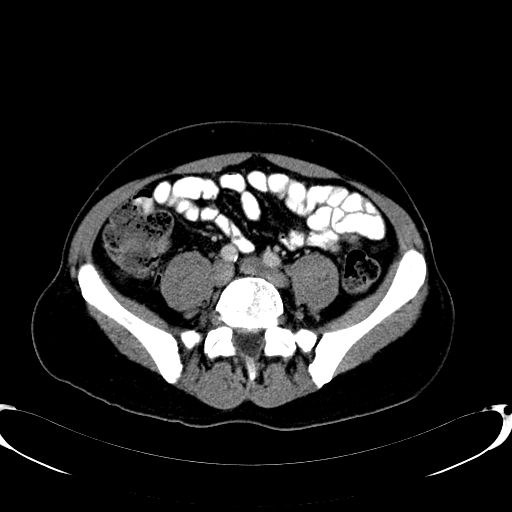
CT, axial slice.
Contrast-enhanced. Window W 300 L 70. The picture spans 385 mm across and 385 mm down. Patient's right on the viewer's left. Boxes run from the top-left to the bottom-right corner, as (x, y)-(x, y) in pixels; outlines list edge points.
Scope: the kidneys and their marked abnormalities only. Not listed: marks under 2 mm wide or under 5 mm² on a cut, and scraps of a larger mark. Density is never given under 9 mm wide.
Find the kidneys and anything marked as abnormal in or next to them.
No kidney is on this slice, which lies roughly 4 cm below the level of the kidneys.